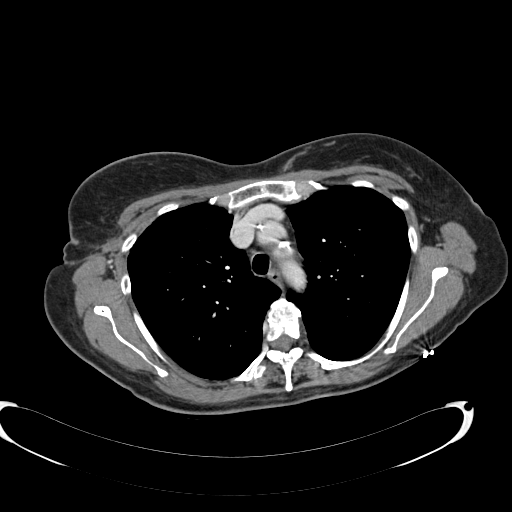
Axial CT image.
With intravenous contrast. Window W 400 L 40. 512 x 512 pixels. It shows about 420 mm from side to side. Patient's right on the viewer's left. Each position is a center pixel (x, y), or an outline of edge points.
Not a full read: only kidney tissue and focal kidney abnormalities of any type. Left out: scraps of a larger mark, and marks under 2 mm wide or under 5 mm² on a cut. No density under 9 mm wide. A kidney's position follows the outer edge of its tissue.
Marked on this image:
No kidney is on this slice, which lies about 19 cm above the level of the kidneys.